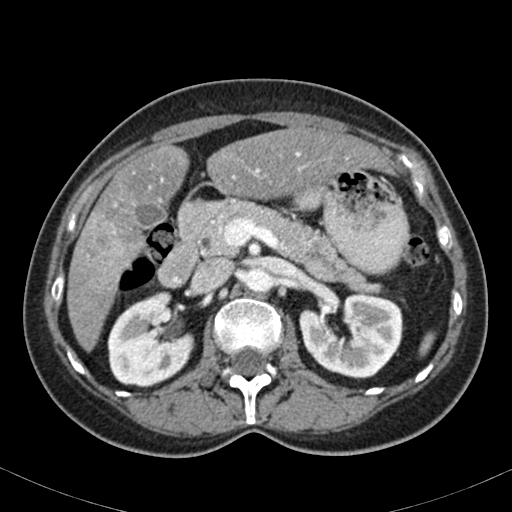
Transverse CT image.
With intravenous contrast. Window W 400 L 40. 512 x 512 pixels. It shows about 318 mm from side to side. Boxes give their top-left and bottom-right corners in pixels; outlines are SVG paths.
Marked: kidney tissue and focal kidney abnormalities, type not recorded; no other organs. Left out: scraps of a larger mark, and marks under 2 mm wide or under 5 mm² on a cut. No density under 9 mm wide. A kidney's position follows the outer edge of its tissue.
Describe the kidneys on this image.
Right kidney tissue: outline M157 293H170L171 300L167 303V307L166 305H165V315L159 317L163 319L161 322L156 323L150 329L152 337L160 345H167L175 343L182 338L190 336L191 348L189 355L186 362L180 369L167 379L155 385L142 386L125 384L114 376L110 366V334L114 324L125 311L140 301L152 297Z, cut through its interpolar region. Left kidney tissue: outline M360 294H366L392 301L399 306L401 311L402 332L400 343L386 364L377 373L369 377H352L345 374L330 371L324 368L306 348L299 321V317L302 312L311 311L319 316L321 319L322 328L326 333L337 341L349 345L351 343L352 338L345 319L344 304L348 297Z, at the level of its interpolar region.
No focal lesion is recorded in either kidney on this cut.